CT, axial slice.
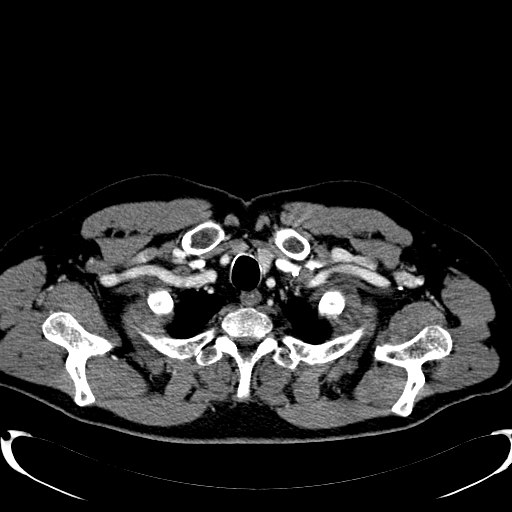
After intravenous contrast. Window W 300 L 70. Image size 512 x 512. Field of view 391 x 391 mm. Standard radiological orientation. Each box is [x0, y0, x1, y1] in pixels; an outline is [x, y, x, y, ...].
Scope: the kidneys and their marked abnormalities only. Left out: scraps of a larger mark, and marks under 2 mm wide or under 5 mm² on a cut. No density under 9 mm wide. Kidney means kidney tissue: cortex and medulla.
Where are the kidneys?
No kidney is on this slice, which lies roughly 30 cm above the level of the kidney.
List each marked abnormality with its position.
None.